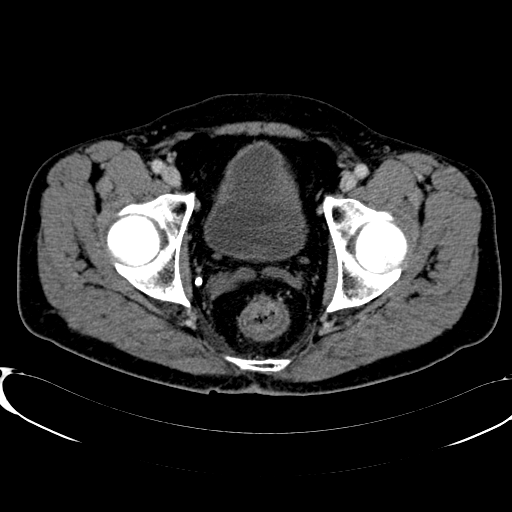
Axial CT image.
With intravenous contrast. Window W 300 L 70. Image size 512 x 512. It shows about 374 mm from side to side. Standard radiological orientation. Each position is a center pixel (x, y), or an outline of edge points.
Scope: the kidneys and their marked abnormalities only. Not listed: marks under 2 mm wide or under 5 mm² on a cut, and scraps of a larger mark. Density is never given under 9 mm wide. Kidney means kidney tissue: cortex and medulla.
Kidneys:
No kidney is on this slice, which lies about 18 cm below the level of the kidneys.